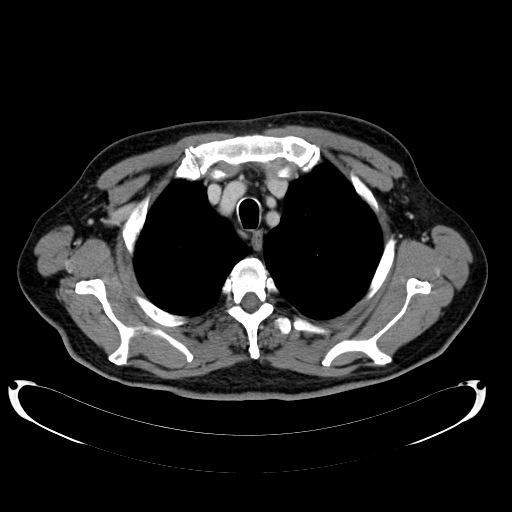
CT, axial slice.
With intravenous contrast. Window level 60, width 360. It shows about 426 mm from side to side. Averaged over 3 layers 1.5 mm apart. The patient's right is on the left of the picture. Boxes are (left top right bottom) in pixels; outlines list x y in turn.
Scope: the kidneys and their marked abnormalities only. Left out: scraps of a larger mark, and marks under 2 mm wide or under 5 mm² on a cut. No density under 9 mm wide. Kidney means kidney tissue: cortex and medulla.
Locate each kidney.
This slice is about 23 cm above the level of the kidneys and shows no kidney.
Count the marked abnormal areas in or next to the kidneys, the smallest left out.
None.